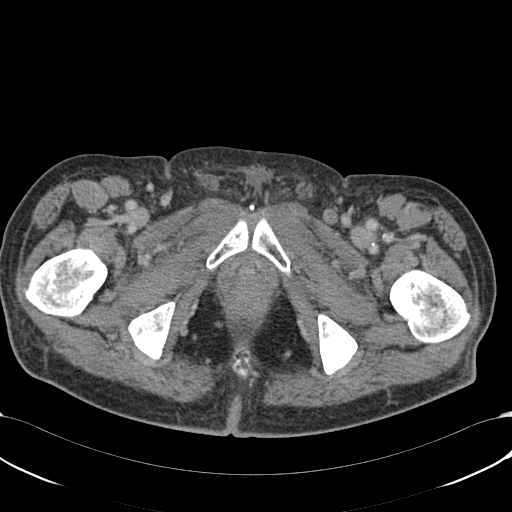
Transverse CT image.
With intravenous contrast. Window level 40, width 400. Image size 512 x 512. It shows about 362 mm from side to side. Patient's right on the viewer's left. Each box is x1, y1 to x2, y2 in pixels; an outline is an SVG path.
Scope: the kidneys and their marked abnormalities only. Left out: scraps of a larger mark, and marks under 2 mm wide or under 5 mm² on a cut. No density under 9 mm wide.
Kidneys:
No kidney is on this slice, which lies about 20 cm below the level of the kidneys.